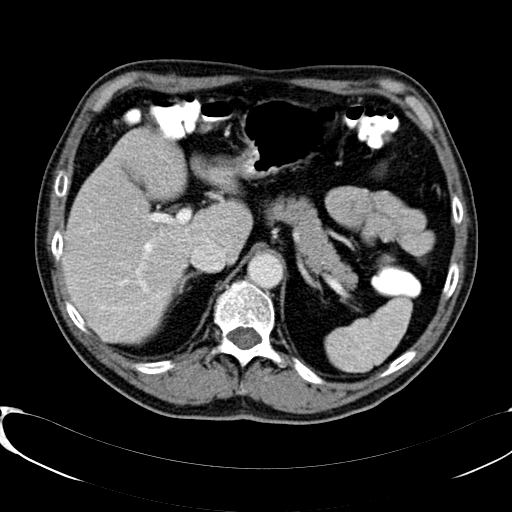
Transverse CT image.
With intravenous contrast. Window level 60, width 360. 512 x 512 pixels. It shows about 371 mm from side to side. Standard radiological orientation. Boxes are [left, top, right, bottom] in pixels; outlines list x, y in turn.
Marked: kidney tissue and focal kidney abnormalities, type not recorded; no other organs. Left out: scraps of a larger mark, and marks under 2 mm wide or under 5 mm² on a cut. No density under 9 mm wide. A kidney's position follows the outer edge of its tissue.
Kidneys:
This slice is less than 3 cm above the level of the kidneys and shows no kidney.